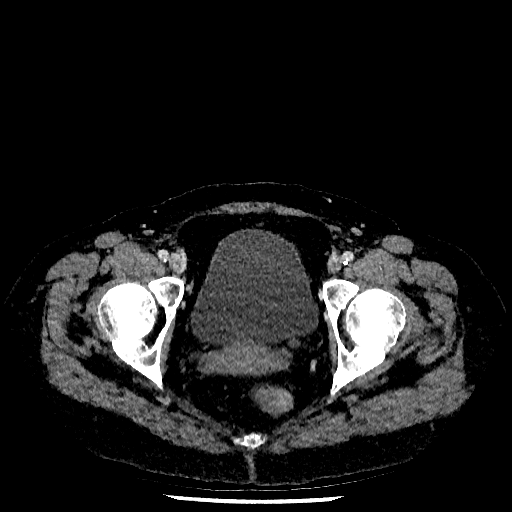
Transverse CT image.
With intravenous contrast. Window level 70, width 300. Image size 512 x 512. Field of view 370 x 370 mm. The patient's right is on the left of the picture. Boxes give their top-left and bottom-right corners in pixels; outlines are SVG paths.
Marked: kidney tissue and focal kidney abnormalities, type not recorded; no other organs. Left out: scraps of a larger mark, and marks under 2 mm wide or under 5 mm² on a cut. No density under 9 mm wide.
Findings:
The slice lies below the level of the kidneys, by roughly 14 cm; no kidney tissue is cut.